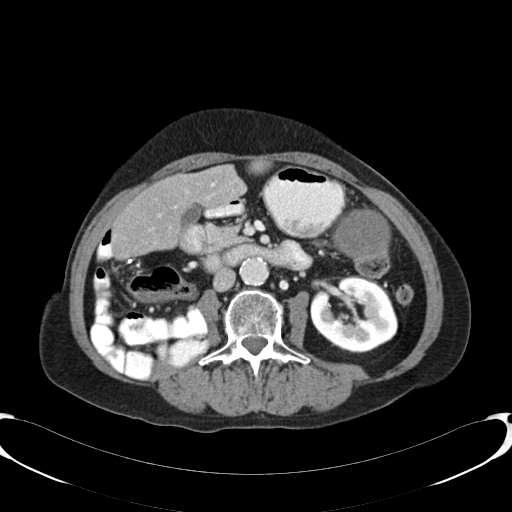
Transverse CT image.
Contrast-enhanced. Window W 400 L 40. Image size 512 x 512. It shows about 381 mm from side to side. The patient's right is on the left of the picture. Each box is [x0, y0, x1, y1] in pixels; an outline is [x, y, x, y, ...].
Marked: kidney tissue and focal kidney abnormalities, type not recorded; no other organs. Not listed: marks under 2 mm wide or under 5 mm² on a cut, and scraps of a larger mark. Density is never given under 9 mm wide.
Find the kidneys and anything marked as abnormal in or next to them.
The right kidney is absent. Left kidney tissue: [309, 275, 398, 354]; the slice crosses its middle third.
No focal lesion is recorded in the left kidney on this cut.